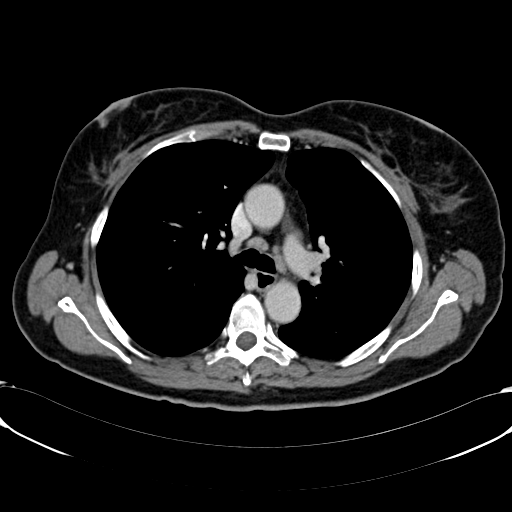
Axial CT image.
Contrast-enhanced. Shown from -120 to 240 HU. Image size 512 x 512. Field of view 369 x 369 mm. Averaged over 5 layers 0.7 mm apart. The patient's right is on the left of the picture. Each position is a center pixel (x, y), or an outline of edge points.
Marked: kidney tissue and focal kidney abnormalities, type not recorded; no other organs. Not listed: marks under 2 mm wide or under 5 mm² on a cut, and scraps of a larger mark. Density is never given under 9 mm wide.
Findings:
This slice is roughly 16 cm above the level of the kidneys and shows no kidney.